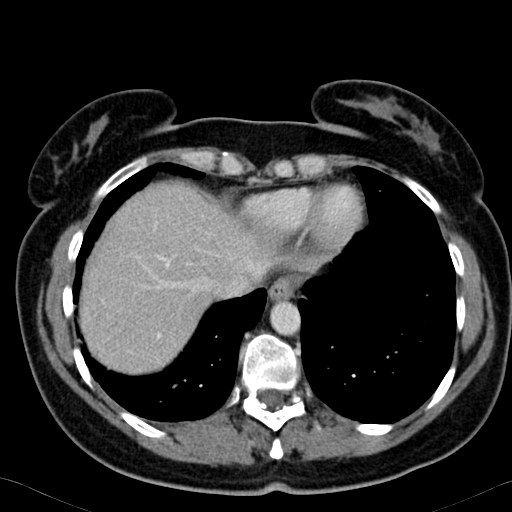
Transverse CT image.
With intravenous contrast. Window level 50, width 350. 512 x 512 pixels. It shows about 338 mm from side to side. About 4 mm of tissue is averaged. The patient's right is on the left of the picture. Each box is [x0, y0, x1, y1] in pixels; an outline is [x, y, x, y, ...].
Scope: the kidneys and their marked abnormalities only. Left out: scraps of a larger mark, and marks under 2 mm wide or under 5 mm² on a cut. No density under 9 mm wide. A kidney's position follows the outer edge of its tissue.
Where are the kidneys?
The slice lies above the level of the kidneys, by about 3 cm; no kidney tissue is cut.
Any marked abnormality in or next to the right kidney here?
No.
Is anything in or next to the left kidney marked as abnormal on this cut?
No.